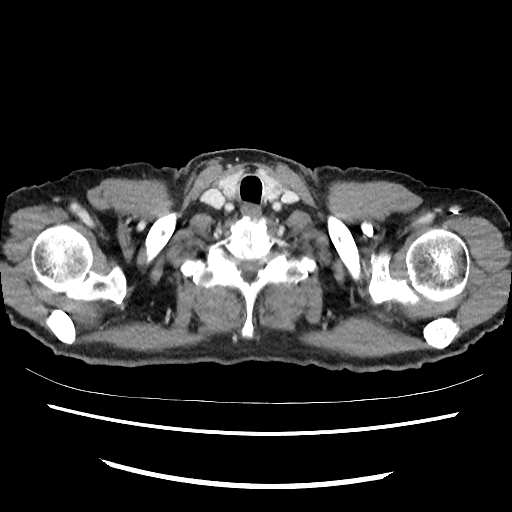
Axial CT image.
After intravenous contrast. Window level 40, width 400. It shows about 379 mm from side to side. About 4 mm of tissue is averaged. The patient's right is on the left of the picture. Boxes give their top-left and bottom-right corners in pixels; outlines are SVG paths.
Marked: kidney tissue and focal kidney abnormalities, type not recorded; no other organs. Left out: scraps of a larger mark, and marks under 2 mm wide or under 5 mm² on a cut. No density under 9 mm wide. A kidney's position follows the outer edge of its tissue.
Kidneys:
No kidney is on this slice, which lies roughly 30 cm above the level of the kidneys.